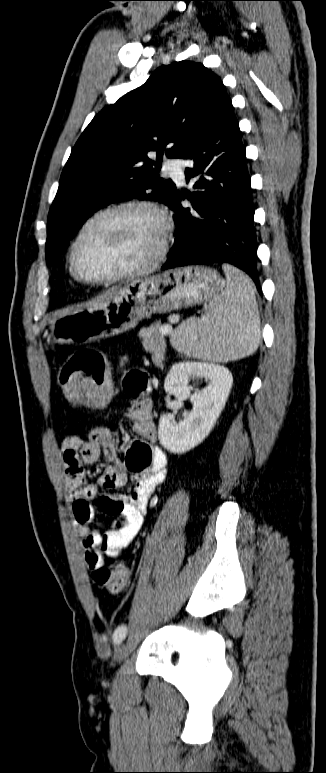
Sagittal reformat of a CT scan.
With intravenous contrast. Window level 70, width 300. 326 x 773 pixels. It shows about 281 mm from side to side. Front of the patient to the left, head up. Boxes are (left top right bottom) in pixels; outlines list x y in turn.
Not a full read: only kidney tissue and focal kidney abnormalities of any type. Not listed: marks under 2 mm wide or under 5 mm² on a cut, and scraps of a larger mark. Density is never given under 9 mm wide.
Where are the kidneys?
Left kidney (157 359 233 455).
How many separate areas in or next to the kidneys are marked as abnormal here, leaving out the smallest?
None.
No focal abnormality is recorded in the left kidney on this cut.